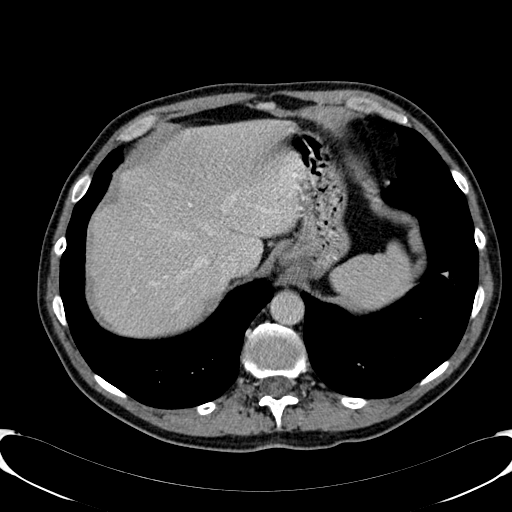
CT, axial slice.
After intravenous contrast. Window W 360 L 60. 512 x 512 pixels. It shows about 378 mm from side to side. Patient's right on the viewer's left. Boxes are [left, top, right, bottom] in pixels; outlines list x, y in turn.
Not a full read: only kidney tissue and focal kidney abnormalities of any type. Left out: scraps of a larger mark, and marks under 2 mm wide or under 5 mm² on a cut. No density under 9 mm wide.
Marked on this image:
The slice lies above the level of the kidney, by roughly 4 cm; no kidney tissue is cut.